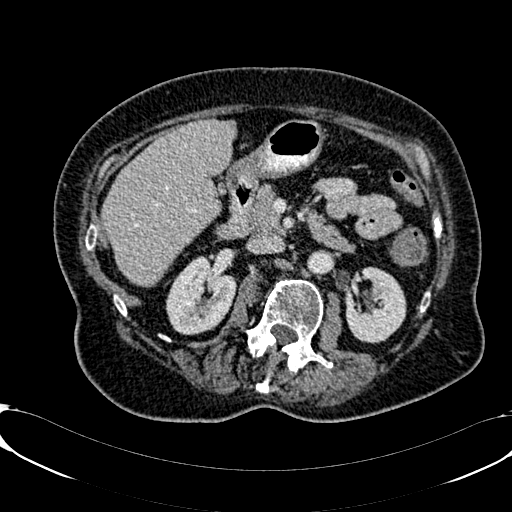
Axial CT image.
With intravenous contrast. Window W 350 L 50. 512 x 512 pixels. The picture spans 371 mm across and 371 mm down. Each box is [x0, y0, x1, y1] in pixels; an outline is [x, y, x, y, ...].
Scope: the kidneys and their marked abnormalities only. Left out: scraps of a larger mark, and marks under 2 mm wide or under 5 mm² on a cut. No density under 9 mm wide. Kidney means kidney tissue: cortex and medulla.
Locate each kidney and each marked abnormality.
Right kidney tissue: [164, 255, 238, 337]. Left kidney [344, 265, 409, 345].
Lesion of the right kidney, at [185, 285, 190, 291]; smaller than 5 mm in this plane.
No focal abnormality is marked in the left kidney on this image.